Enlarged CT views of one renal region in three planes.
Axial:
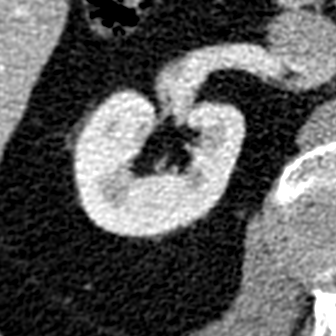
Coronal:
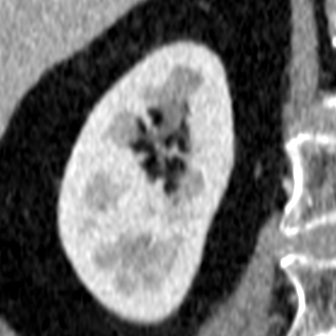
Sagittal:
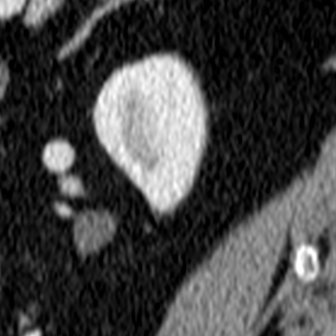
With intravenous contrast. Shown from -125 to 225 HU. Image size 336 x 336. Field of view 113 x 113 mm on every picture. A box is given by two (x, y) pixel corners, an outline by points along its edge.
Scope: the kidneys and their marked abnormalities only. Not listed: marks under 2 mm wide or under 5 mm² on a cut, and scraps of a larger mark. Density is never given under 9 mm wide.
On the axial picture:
Right kidney (73, 88)-(249, 240).
No focal abnormality is marked in the right kidney on this image.
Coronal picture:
Right kidney tissue: (55, 34)-(237, 326).
No focal abnormality is marked in the right kidney on this image.
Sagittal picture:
The right renal parenchyma is at (91, 51)-(210, 214).
No focal lesion is recorded in the right kidney on this cut.